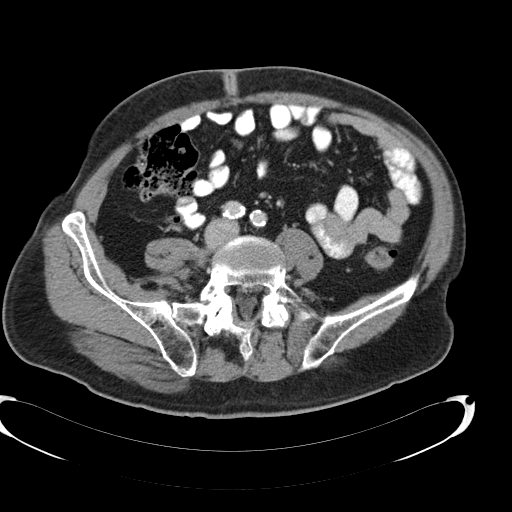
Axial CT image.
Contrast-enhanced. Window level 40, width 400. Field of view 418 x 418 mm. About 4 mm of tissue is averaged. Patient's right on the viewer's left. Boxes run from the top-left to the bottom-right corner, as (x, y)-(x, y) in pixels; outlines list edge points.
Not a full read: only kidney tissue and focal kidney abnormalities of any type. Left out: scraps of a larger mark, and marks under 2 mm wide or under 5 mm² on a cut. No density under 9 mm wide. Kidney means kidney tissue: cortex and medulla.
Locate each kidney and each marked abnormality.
The slice lies below the level of the kidneys, by roughly 4 cm; no kidney tissue is cut.